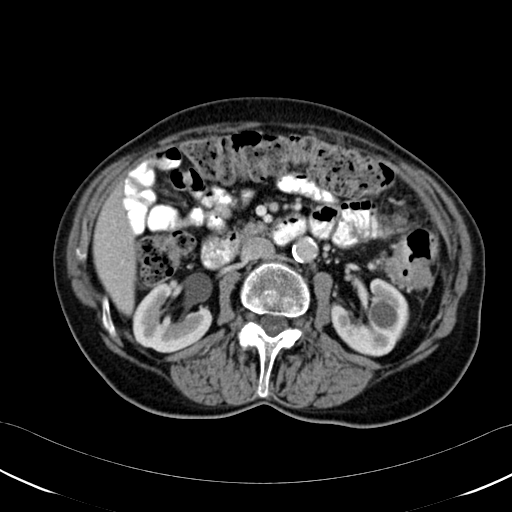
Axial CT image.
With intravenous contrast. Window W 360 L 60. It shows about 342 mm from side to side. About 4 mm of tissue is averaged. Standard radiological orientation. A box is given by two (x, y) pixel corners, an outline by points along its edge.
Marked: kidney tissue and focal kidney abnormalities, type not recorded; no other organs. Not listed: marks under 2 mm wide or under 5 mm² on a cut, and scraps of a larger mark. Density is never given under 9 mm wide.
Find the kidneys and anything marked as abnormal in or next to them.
Right kidney tissue: outline (159, 284) (166, 284) (169, 287) (169, 295) (166, 297) (165, 302) (160, 308) (161, 322) (179, 322) (187, 314) (195, 313) (201, 308) (207, 308) (211, 313) (211, 325) (208, 331) (196, 343) (191, 344) (190, 346) (187, 346) (184, 349) (176, 350) (175, 352) (160, 352) (156, 351) (156, 349) (150, 349) (149, 347) (142, 346) (140, 343) (136, 341) (133, 332) (133, 319) (136, 310) (138, 309) (141, 302) (144, 300) (145, 296); the slice crosses its middle third. Left kidney tissue: outline (377, 278) (380, 280) (386, 281) (387, 283) (392, 284) (404, 296) (407, 302) (407, 309) (409, 310) (409, 319) (407, 320) (406, 328) (401, 333) (400, 338) (392, 348) (391, 352) (376, 357) (369, 355) (362, 355) (361, 353) (353, 350) (348, 344) (344, 343) (341, 340) (340, 336) (337, 334) (334, 326) (332, 325) (332, 305) (343, 305) (346, 308) (347, 312) (349, 313) (350, 319) (357, 325) (367, 325) (369, 316) (371, 319) (379, 327) (391, 327) (397, 318) (397, 313) (394, 308) (387, 302) (379, 302) (371, 306) (371, 299) (373, 298) (373, 294) (371, 293) (371, 281) (376, 280), at the level of its middle third.
[{"finding": "lesion", "kidney": "left", "size": "19 by 17 mm", "density": "attenuation near 20 HU, near water density", "location": "outline (378, 302) (388, 302) (394, 307) (397, 312) (396, 322) (390, 328) (380, 328) (371, 320) (370, 317) (371, 308) (374, 304)"}]
No lesion is recorded in the right kidney on this cut.